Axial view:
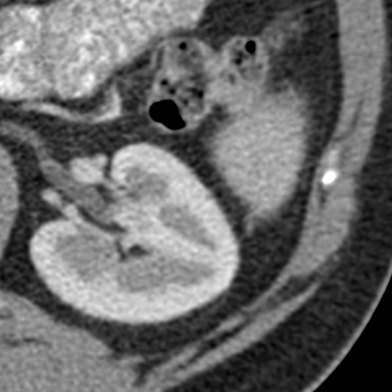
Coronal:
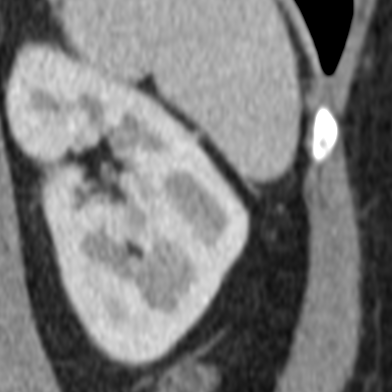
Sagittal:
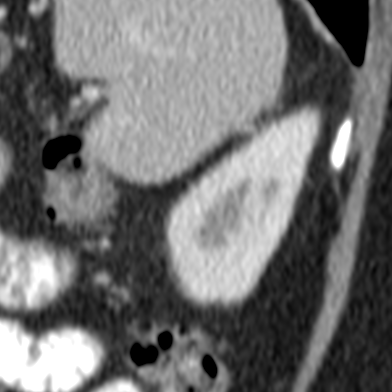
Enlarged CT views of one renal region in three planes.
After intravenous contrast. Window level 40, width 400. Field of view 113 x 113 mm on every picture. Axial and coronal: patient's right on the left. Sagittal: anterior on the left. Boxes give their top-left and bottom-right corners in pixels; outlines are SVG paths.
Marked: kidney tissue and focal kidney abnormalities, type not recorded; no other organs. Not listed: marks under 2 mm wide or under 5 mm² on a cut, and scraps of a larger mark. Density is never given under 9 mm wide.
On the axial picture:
Left kidney tissue: outline M141 142L148 143L157 150H167L179 159V163L186 164L183 167L184 169L213 198L219 212L229 224L237 240V270L231 284L227 285L226 291L220 294L218 292L202 305H194L184 315L178 316L172 321H162L160 323L114 321L109 318H102L88 310H83L57 297L33 263V240L35 235L54 218L86 221L87 226L100 234L108 230L113 234H121L124 237H132L134 239L145 228L148 224V210L145 204L136 195H128L114 186V156L118 155L119 151L128 145H136Z; the slice crosses its interpolar region.
No focal lesion is recorded in the left kidney on this cut.
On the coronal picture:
Left kidney tissue: outline M34 49H45L63 56L80 59L123 80L142 94L153 96L171 114L212 164L224 175L228 185L247 212V236L244 245L222 278L213 302L181 340L150 364L143 366L120 365L78 319L64 288L51 239L48 208L43 198L49 172L53 167L77 169L87 185L95 193L102 194L110 204H126L134 195L146 193L148 191L147 186L139 181L142 176L139 173L129 171L127 166L118 160V155L111 144L116 139L113 137H82L67 152L65 155L67 161L64 163L39 161L16 140L7 112L8 81L17 60Z.
The left kidney shows no marked focal lesion here.
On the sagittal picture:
Left kidney tissue: outline M303 113L315 116L320 134L307 162L299 189L293 222L277 241L252 291L246 298L233 305L204 303L179 291L174 280L166 242V222L178 207L179 201L201 179L245 145L255 140L279 119L286 115Z.
No focal abnormality is marked in the left kidney on this image.